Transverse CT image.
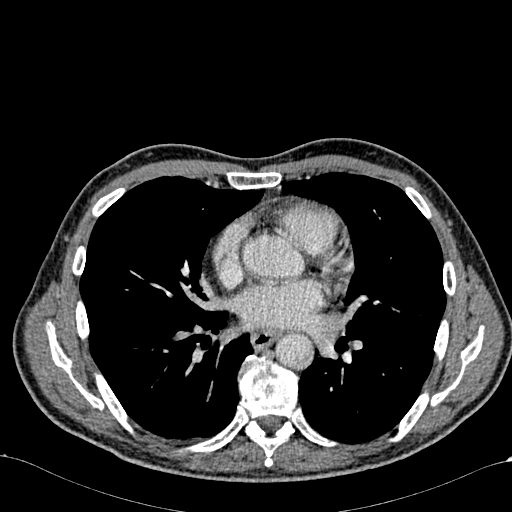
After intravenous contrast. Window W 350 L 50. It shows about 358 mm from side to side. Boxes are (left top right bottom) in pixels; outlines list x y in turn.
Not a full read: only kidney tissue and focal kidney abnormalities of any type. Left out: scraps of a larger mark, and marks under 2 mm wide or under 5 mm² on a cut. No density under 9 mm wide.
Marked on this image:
The slice lies above the level of the kidney, by roughly 13 cm; no kidney tissue is cut.